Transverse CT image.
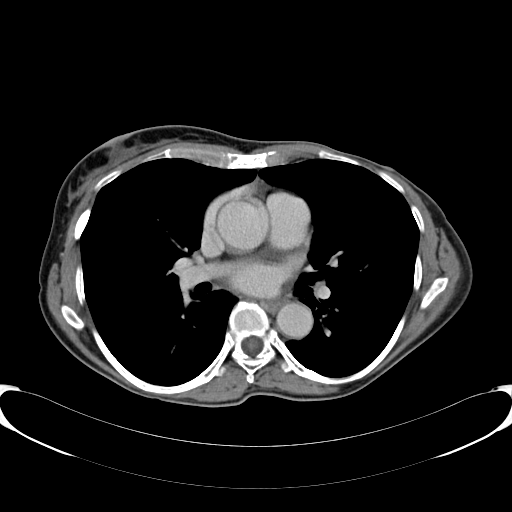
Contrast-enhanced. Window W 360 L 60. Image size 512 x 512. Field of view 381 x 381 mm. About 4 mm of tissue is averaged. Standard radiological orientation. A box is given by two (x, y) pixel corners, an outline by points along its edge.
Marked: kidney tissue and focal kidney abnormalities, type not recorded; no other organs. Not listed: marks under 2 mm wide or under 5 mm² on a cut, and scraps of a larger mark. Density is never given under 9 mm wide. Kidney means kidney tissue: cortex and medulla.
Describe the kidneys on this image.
The slice lies above the level of the kidneys, by about 12 cm; no kidney tissue is cut.